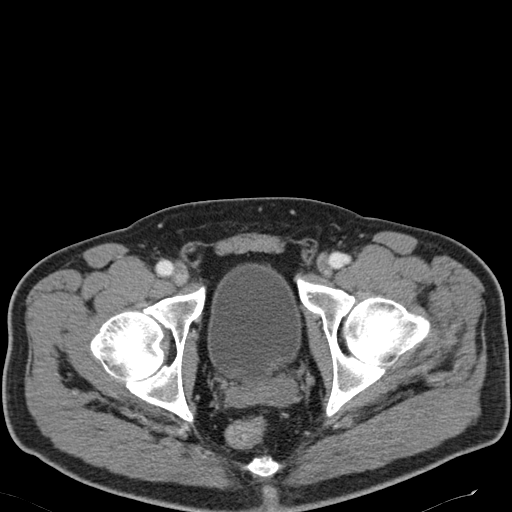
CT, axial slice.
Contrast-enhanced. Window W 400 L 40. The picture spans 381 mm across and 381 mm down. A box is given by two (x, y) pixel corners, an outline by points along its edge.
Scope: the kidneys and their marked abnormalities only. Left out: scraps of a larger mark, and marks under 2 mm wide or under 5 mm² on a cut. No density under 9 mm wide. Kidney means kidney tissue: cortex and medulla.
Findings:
The slice lies below the level of the kidneys, by roughly 20 cm; no kidney tissue is cut.